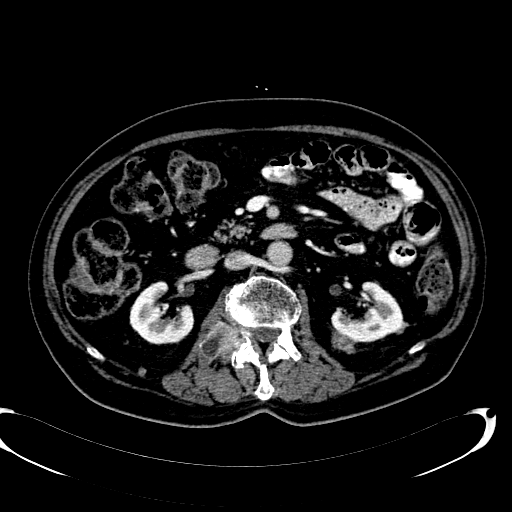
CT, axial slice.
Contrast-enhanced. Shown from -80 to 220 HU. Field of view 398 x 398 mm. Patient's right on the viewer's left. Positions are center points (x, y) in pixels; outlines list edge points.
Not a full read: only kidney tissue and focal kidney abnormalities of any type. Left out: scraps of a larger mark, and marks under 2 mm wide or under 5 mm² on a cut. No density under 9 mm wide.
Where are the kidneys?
Right kidney tissue: outline (157, 282) (166, 282) (169, 286) (168, 291) (158, 299) (157, 304) (155, 305) (162, 311) (163, 318) (167, 320) (173, 319) (186, 306) (190, 306) (194, 313) (194, 324) (190, 333) (182, 340) (175, 343) (169, 343) (166, 345) (156, 345) (142, 338) (139, 333) (131, 326) (130, 321) (131, 308) (136, 298) (145, 288), at the level of its mid portion. Left kidney tissue: outline (369, 281) (379, 284) (386, 291) (388, 291) (395, 297) (401, 308) (403, 321) (400, 327) (395, 332) (385, 337) (371, 342) (355, 342) (350, 340) (346, 336) (342, 335) (332, 325) (331, 317) (336, 309) (340, 307) (342, 312) (346, 316) (361, 322) (363, 321) (365, 319) (364, 315) (368, 309) (375, 307) (371, 296) (363, 290) (362, 285) (363, 283); the slice crosses its mid portion.
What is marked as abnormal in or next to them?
2.4 x 1.4 cm focal abnormality of the left kidney, posteromedial part, outline (333, 329) (338, 330) (344, 336) (347, 336) (349, 338) (355, 349) (355, 352) (347, 353) (339, 348) (333, 349) (331, 347) (331, 341) (332, 340) (331, 331); average density 60 HU, lower than the kidney tissue beside it (about 185 HU).
The left kidney has a focal abnormality of 1.0 x 0.6 cm, lateral part, at center (402, 328).
The right kidney shows no marked focal abnormality here.